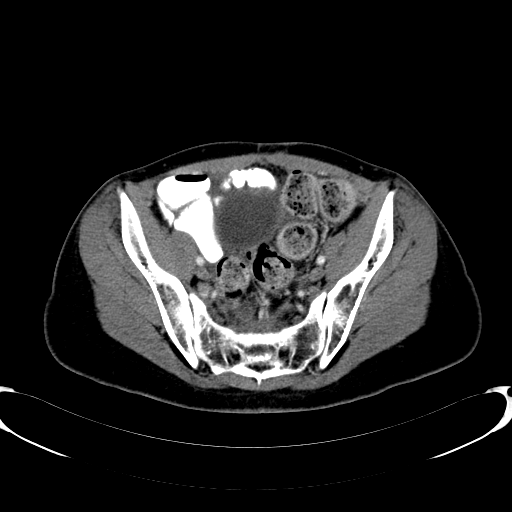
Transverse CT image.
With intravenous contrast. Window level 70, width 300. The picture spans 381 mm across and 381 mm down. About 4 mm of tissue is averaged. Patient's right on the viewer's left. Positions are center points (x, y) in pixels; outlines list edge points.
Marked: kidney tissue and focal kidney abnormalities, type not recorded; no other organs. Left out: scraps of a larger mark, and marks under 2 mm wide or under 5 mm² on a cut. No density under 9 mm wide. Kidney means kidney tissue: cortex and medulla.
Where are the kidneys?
This slice is about 9 cm below the level of the kidneys and shows no kidney.
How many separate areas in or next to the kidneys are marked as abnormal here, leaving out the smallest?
None.